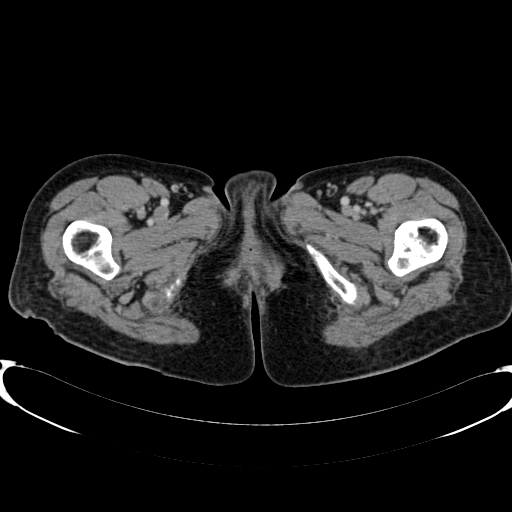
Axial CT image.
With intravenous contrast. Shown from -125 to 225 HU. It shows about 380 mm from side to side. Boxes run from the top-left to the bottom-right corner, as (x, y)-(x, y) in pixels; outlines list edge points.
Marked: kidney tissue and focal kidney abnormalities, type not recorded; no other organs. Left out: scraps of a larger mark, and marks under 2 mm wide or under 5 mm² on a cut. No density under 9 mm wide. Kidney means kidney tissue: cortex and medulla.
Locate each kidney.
No kidney is on this slice, which lies about 21 cm below the level of the kidneys.
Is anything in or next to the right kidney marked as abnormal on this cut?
No.
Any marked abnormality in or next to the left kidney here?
No.